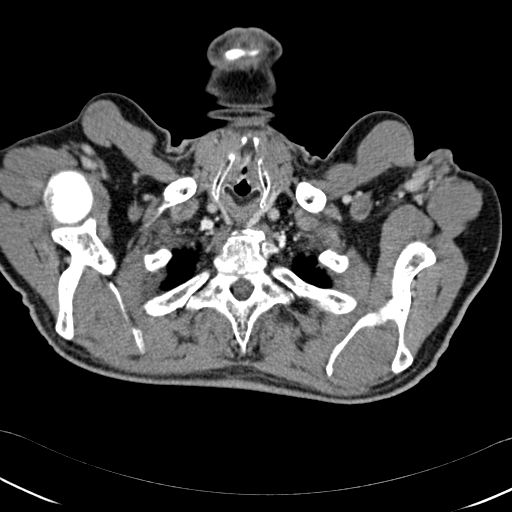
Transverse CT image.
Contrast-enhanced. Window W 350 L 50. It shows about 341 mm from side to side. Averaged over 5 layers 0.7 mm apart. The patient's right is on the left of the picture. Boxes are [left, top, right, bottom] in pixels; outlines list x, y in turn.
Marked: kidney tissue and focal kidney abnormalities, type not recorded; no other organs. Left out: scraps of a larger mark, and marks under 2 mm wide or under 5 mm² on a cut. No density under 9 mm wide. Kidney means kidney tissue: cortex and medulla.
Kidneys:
The slice lies above the level of the kidneys, by roughly 25 cm; no kidney tissue is cut.